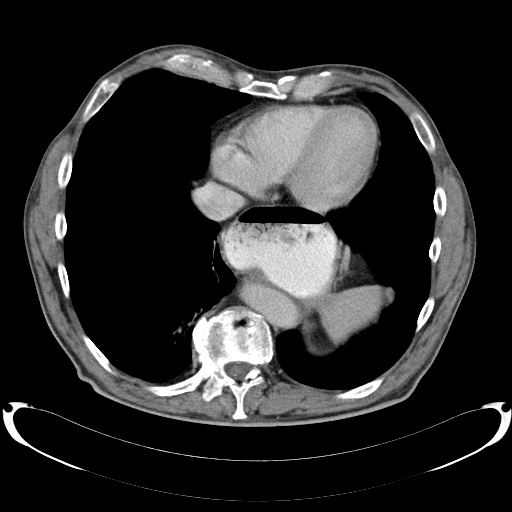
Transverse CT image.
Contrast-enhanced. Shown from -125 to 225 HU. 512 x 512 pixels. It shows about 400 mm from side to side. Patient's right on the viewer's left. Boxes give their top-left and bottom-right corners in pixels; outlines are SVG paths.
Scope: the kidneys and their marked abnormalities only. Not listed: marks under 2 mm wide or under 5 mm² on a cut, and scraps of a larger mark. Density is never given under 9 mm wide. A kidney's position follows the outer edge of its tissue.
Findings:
No kidney is on this slice, which lies less than 3 cm above the level of the kidneys.